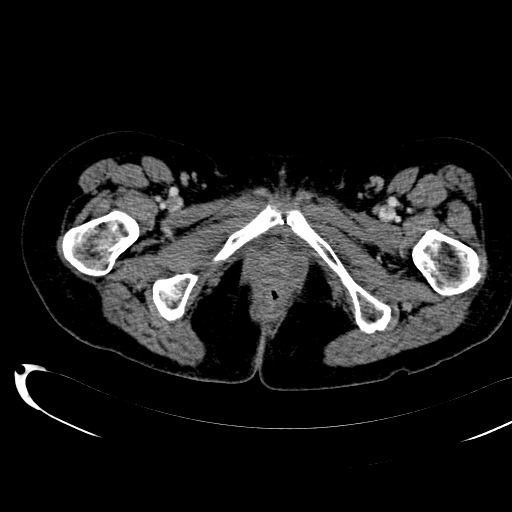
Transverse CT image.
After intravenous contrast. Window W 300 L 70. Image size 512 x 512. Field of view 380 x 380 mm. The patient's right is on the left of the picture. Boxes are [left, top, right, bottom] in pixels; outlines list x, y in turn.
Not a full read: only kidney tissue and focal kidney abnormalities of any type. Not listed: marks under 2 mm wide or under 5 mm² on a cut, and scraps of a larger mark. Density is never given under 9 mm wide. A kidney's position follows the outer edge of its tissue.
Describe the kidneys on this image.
No kidney is on this slice, which lies about 24 cm below the level of the kidneys.